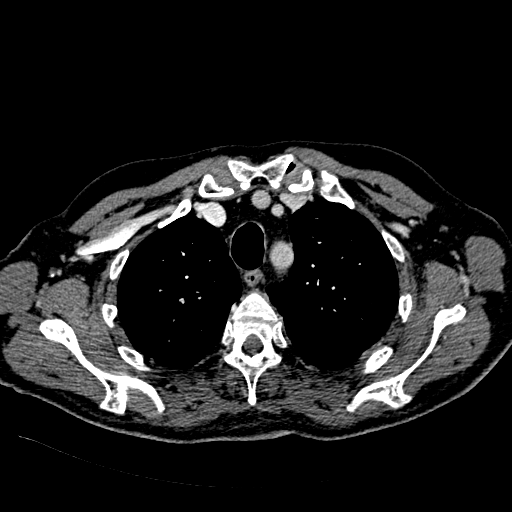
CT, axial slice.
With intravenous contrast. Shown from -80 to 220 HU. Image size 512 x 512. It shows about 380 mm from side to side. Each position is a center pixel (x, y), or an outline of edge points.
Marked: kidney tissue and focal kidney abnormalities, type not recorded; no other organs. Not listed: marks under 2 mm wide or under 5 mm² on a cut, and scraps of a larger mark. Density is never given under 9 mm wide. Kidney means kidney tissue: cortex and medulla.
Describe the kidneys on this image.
This slice is roughly 22 cm above the level of the kidneys and shows no kidney.